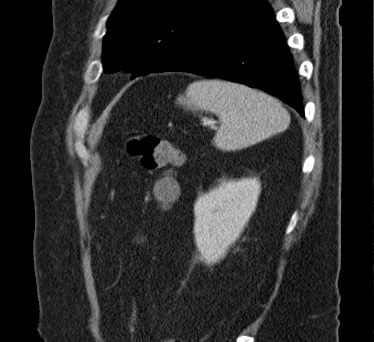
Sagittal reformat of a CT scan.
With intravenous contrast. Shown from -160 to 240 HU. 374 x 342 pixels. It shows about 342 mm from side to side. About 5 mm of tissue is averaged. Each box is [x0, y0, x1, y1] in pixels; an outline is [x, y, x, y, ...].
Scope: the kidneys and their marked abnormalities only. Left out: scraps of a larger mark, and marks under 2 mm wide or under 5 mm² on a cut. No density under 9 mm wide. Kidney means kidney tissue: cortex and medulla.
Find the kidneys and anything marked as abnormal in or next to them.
Left kidney tissue: [192, 175, 262, 267].
No focal lesion is recorded in the left kidney on this cut.